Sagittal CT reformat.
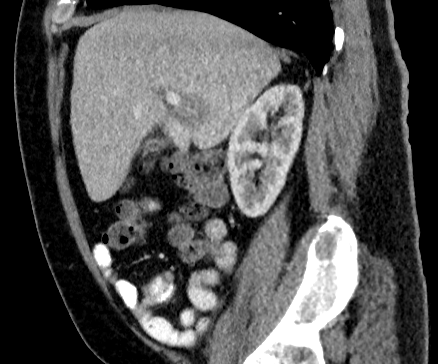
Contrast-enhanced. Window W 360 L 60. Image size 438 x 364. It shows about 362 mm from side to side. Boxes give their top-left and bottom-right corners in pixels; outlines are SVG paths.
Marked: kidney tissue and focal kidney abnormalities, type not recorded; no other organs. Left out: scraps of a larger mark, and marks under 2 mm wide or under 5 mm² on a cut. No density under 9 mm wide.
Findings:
Right kidney tissue: outline M277 85H295L299 87L301 90L304 103L301 143L296 156L292 161L287 172L284 185L271 207L262 216L257 218H248L239 209L231 186L230 171L227 164L229 140L239 119L248 108L265 92Z.
The right kidney shows no marked lesion here.